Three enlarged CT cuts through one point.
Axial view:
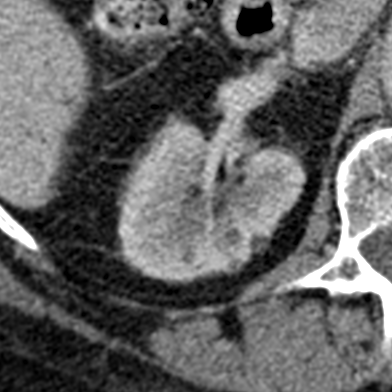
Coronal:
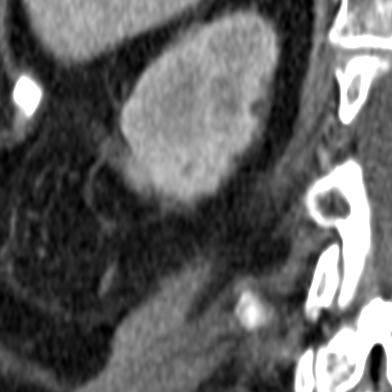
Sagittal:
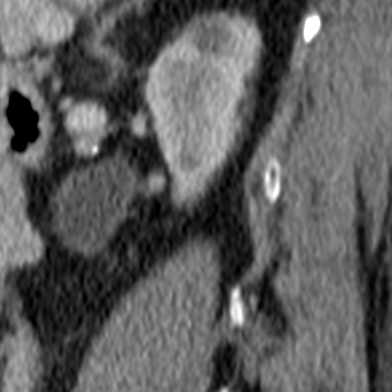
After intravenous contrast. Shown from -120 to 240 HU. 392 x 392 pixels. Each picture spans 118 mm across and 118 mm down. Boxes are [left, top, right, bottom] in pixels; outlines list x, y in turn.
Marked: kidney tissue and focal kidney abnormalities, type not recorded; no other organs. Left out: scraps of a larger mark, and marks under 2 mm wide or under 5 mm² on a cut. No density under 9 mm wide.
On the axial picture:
Right kidney tissue: outline [172, 113, 180, 114, 188, 124, 193, 124, 199, 136, 207, 141, 207, 147, 202, 155, 202, 163, 199, 166, 194, 182, 194, 195, 206, 204, 219, 204, 223, 200, 226, 189, 231, 187, 234, 170, 248, 154, 259, 148, 276, 148, 283, 153, 292, 154, 295, 157, 296, 163, 301, 165, 304, 173, 304, 185, 301, 192, 296, 195, 293, 206, 277, 222, 271, 235, 254, 234, 250, 238, 250, 257, 245, 262, 240, 258, 233, 258, 226, 265, 226, 271, 195, 277, 188, 282, 168, 282, 138, 271, 137, 267, 124, 257, 124, 241, 121, 236, 121, 200, 124, 195, 124, 189, 127, 186, 130, 170, 135, 167, 138, 157, 143, 149, 148, 146, 148, 141, 156, 133, 156, 128].
6 mm lesion of the right kidney, posteromedial part, at [224, 226, 246, 249].
Lesion of the right kidney, posteromedial part, 5 mm, at [224, 256, 244, 273].
The right kidney has a lesion of 8 mm, posteromedial part, at [248, 232, 273, 257].
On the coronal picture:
Right kidney tissue: outline [240, 7, 256, 9, 273, 27, 277, 41, 277, 58, 273, 76, 263, 80, 264, 88, 262, 95, 250, 105, 251, 110, 260, 121, 260, 131, 255, 141, 222, 185, 213, 192, 198, 193, 193, 197, 170, 197, 155, 188, 137, 185, 129, 165, 130, 155, 135, 149, 134, 146, 125, 141, 121, 131, 124, 104, 129, 94, 136, 87, 138, 79, 153, 64, 154, 59, 183, 33, 195, 34, 207, 24, 210, 18, 217, 17, 228, 9].
- Lesion of the right kidney, lateral part, 13 mm, at [93, 135, 138, 169].
- Lesion of the right kidney, at [183, 20, 208, 37]; seen only at its margin on this cut.
- Lesion of the right kidney, medial part, 14 mm, outline [262, 77, 271, 77, 273, 79, 275, 89, 275, 97, 272, 104, 272, 110, 269, 115, 269, 118, 266, 122, 260, 122, 251, 113, 248, 104, 260, 95, 262, 90, 262, 83, 260, 79].
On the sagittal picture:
Right kidney tissue: outline [215, 9, 225, 9, 237, 13, 250, 21, 256, 29, 260, 40, 260, 55, 257, 66, 243, 79, 244, 91, 234, 110, 239, 120, 233, 146, 207, 185, 193, 192, 184, 192, 176, 185, 169, 171, 164, 153, 157, 141, 148, 104, 143, 94, 154, 59, 179, 35, 182, 29, 189, 32, 189, 39, 203, 57, 212, 57, 223, 49, 232, 35, 217, 22].
The right kidney has a lesion of 7 mm, at [174, 150, 202, 173].
14 mm lesion of the right kidney, upper third, at [185, 10, 234, 59].
The right kidney has a lesion of 15 mm, posterior part, at [232, 70, 258, 124].
The lesion at [248, 232, 273, 257] (axial), [246, 75, 277, 124] (coronal) and [232, 70, 258, 124] (sagittal) is one and the same: right kidney, posteromedial upper third, 8 x 7 x 15 mm (transverse x AP x craniocaudal).